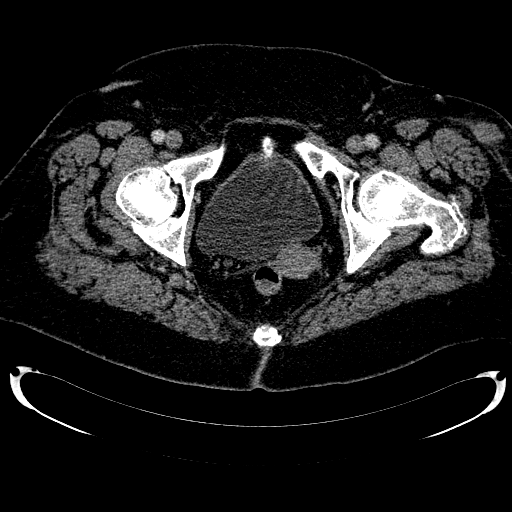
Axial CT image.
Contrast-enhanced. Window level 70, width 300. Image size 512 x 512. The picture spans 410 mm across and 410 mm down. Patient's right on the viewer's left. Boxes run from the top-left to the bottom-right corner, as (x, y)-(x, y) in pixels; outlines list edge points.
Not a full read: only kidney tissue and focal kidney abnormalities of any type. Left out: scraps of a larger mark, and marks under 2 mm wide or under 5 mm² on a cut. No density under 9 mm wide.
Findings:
No kidney is on this slice, which lies about 16 cm below the level of the kidney.